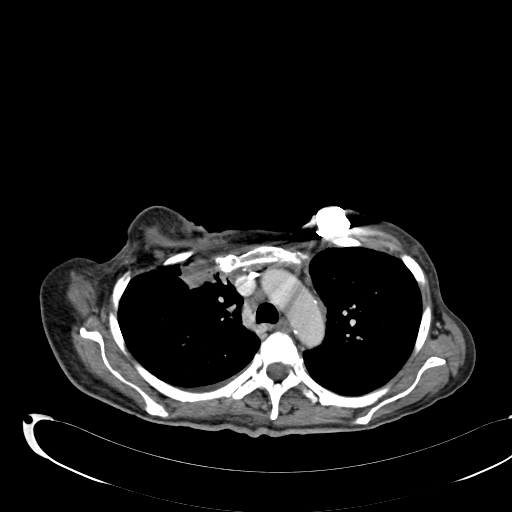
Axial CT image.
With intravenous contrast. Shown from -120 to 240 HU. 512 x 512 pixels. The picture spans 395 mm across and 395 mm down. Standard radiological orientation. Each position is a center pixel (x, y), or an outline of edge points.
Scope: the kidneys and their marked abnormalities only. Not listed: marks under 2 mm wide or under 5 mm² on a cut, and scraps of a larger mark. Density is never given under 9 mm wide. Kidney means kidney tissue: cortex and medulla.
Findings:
This slice is roughly 15 cm above the level of the kidneys and shows no kidney.